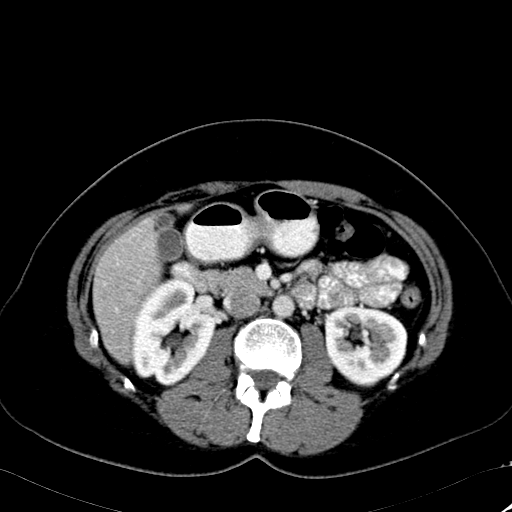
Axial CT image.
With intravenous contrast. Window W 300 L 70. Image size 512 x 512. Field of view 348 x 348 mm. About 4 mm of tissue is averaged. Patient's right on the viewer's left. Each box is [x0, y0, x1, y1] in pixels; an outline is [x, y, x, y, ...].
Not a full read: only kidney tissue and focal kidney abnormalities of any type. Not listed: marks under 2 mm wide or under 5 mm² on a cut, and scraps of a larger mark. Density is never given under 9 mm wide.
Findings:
Right kidney [132, 278, 218, 387]. Left kidney [323, 306, 409, 387].
No focal abnormality is recorded in either kidney on this cut.